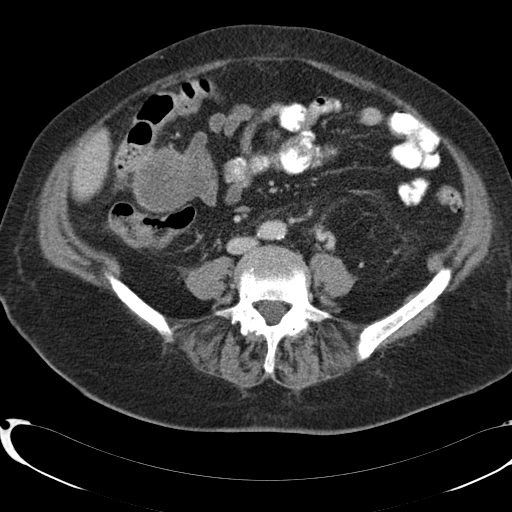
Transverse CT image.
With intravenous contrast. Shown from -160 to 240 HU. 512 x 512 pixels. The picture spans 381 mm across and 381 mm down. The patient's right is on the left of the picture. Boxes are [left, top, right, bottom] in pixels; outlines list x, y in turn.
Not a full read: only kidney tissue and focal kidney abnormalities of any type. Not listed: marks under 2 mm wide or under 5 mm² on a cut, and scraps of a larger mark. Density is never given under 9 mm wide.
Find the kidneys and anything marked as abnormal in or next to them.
The slice lies below the level of the kidneys, by less than 3 cm; no kidney tissue is cut.